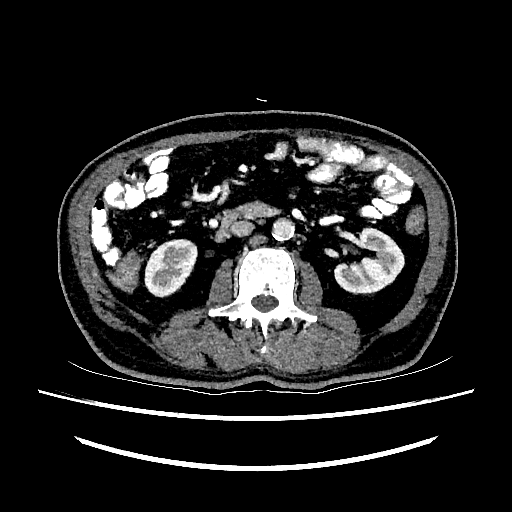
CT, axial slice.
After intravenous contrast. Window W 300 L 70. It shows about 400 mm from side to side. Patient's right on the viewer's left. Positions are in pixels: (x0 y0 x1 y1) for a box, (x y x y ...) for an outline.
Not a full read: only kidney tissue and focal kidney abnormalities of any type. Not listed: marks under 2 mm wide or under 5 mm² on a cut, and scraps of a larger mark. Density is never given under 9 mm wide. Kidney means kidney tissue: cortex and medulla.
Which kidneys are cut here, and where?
Right kidney tissue: (143 238 199 297), at the level of its lower third. Left kidney (332 226 407 296), cut through its middle third.
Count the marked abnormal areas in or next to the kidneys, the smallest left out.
None.
No abnormality is recorded in either kidney on this cut.